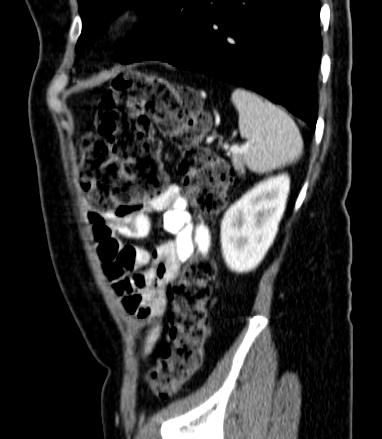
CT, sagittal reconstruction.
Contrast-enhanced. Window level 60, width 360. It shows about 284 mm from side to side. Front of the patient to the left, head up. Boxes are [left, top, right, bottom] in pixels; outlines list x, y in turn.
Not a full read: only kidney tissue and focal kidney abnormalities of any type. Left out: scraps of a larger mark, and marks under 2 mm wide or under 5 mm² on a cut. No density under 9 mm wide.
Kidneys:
Left kidney [218, 172, 292, 274].
No lesion is recorded in the left kidney on this cut.